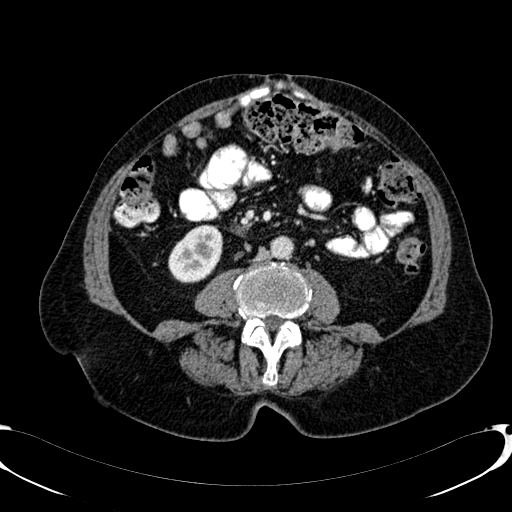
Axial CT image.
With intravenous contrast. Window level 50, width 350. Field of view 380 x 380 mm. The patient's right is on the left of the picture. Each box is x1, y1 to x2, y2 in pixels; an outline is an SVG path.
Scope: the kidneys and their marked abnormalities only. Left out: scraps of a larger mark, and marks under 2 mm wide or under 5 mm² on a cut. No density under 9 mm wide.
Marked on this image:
The right renal parenchyma is at x1=166 y1=224 x2=224 y2=284; the slice crosses its lower third. The left kidney is not seen on this cut.
No lesion is recorded in the right kidney on this cut.